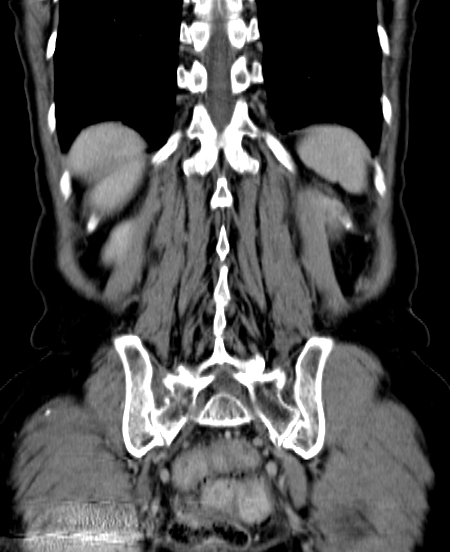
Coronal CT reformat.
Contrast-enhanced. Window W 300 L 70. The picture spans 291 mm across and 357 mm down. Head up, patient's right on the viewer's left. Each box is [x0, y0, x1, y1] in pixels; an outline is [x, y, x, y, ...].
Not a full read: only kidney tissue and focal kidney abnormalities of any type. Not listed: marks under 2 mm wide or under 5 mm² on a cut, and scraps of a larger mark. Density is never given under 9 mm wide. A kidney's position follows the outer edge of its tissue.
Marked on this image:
Right kidney tissue: outline [122, 223, 129, 223, 131, 226, 130, 235, 126, 243, 125, 249, 117, 259, 113, 260, 111, 262, 106, 262, 103, 257, 103, 251, 105, 245, 112, 231, 118, 225]. Left kidney tissue: outline [314, 192, 329, 192, 334, 197, 338, 206, 338, 212, 333, 221, 330, 221, 322, 216, 319, 212, 313, 194].
No abnormality is recorded in either kidney on this cut.